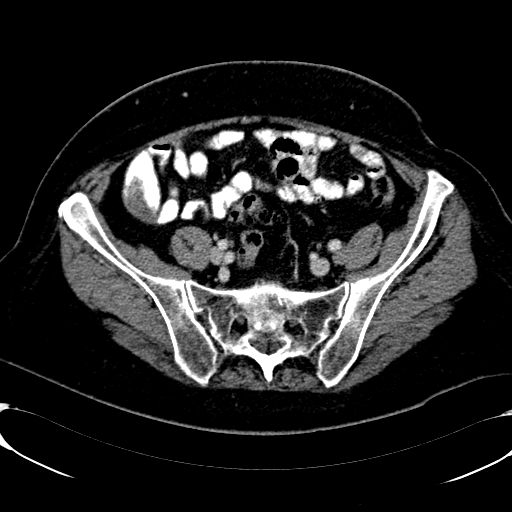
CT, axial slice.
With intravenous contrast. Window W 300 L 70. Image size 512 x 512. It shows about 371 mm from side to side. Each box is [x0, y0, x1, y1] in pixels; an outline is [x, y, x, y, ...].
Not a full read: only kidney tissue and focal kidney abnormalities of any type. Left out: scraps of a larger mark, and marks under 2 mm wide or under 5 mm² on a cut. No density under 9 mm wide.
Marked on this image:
This slice is roughly 7 cm below the level of the kidneys and shows no kidney.